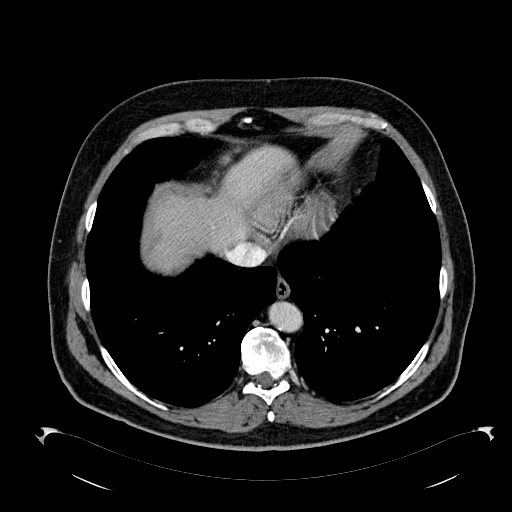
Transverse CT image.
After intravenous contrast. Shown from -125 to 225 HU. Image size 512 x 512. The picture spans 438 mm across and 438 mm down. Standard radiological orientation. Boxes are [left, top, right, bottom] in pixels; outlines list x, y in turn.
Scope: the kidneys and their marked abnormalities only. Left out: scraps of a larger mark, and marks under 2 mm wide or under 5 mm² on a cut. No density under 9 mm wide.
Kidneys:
No kidney is on this slice, which lies about 8 cm above the level of the kidneys.